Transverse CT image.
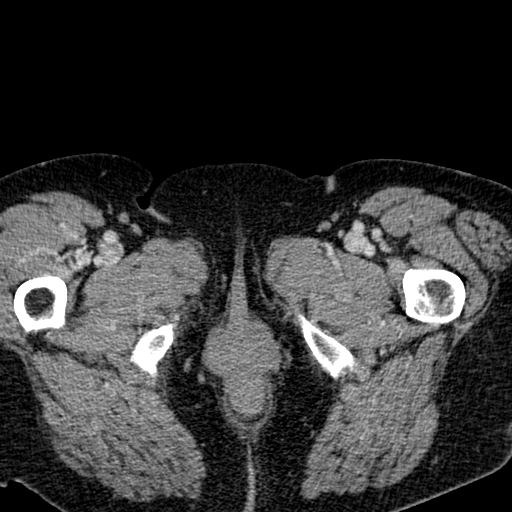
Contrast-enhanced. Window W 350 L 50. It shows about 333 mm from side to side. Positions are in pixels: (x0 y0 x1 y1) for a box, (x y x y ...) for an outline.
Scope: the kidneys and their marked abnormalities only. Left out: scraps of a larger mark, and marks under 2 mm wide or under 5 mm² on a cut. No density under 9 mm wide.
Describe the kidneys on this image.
The slice lies below the level of the kidneys, by about 22 cm; no kidney tissue is cut.